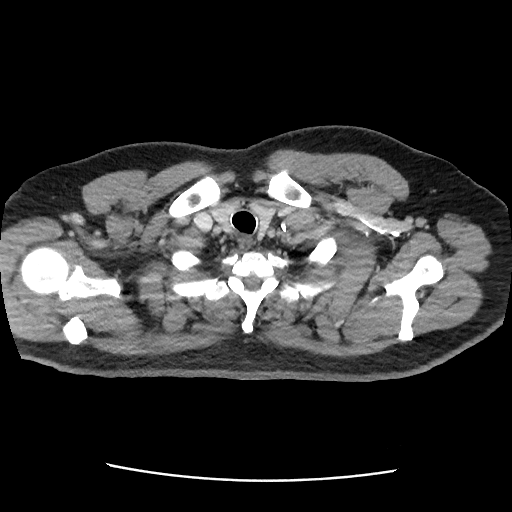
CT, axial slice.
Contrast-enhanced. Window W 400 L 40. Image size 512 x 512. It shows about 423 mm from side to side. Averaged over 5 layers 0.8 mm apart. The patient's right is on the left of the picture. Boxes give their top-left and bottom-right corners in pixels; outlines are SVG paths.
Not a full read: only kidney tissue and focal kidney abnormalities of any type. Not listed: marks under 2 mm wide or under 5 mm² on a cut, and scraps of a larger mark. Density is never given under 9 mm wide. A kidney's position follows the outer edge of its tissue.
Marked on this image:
This slice is roughly 27 cm above the level of the kidneys and shows no kidney.